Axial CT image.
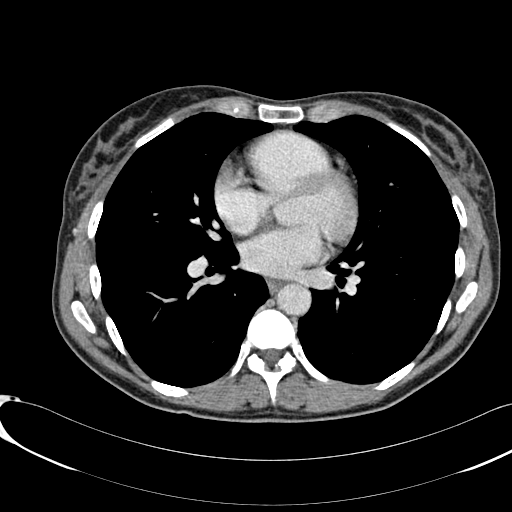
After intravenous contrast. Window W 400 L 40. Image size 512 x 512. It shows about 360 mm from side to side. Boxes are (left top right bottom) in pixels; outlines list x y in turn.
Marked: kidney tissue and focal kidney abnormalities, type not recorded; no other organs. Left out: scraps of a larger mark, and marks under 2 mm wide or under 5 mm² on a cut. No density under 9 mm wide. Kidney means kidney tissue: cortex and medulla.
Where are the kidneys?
The slice lies above the level of the kidneys, by about 9 cm; no kidney tissue is cut.
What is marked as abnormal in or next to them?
None.